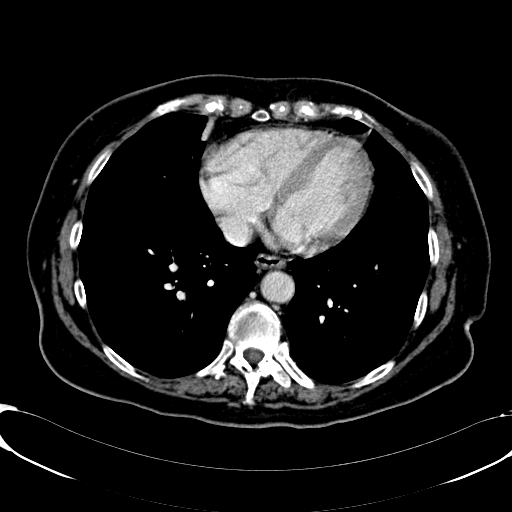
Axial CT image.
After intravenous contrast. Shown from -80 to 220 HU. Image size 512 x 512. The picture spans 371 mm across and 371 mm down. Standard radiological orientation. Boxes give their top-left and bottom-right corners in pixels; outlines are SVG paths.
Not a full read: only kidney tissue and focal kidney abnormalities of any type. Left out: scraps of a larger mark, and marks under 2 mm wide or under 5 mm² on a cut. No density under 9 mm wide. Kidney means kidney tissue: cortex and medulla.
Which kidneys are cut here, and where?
This slice is roughly 6 cm above the level of the kidneys and shows no kidney.
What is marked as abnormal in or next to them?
None.